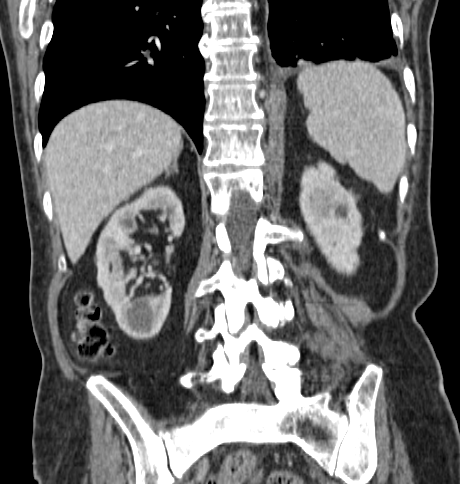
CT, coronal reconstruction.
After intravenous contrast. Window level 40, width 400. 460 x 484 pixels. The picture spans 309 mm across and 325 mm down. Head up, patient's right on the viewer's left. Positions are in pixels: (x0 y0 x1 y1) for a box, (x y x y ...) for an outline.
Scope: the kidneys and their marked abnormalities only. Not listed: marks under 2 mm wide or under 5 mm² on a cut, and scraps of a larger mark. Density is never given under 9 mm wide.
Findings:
Right kidney tissue: (95 186 186 341). Left kidney (297 159 364 277).
Right renal focal abnormality, at (123 216 133 229); only its edge is cut here. Focal abnormality of the right kidney, lower third, 21 x 17 mm, at (127 303 152 333); attenuation near 25 HU, lower than the kidney tissue beside it (about 110 HU). The right kidney has a focal abnormality of 6 x 4 mm, medial upper third, at (165 207 174 217). 10 x 9 mm focal abnormality of the left kidney, lateral middle third, at (334 203 349 220); average density 5 HU, near water density.